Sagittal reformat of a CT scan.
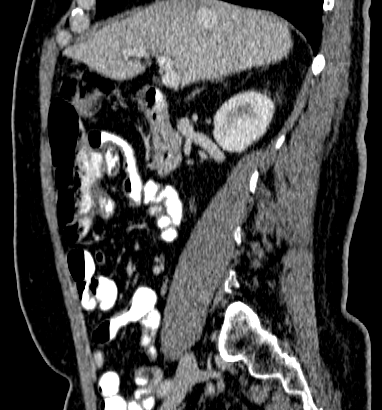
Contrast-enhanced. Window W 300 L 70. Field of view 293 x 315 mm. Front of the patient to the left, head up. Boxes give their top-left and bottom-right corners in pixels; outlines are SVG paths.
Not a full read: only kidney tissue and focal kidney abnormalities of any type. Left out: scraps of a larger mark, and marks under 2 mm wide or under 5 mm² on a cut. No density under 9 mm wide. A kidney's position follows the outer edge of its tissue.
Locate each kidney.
Right kidney x1=212 y1=86 x2=276 y2=154.
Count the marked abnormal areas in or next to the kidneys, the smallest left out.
None.
No focal lesion is recorded in the right kidney on this cut.